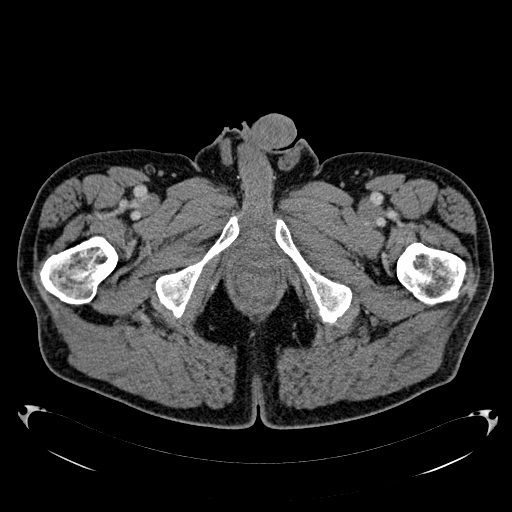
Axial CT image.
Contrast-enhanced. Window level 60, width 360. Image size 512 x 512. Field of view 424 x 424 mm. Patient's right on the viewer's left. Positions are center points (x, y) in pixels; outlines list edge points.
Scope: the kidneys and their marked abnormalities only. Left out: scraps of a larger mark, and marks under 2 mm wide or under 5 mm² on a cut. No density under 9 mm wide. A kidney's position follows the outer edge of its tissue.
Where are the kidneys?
The slice lies below the level of the kidney, by about 23 cm; no kidney tissue is cut.
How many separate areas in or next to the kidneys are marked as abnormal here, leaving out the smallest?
None.